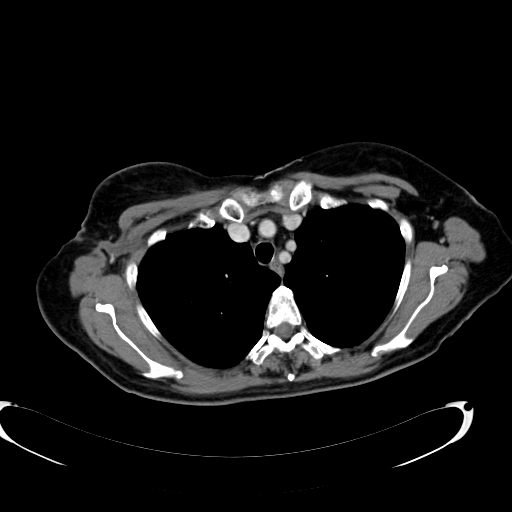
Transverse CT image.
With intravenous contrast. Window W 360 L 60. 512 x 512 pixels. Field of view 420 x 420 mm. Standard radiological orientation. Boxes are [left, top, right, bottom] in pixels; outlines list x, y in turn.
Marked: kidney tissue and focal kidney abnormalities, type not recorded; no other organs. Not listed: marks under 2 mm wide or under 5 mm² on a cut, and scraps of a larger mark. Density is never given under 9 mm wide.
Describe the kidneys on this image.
The slice lies above the level of the kidneys, by about 21 cm; no kidney tissue is cut.